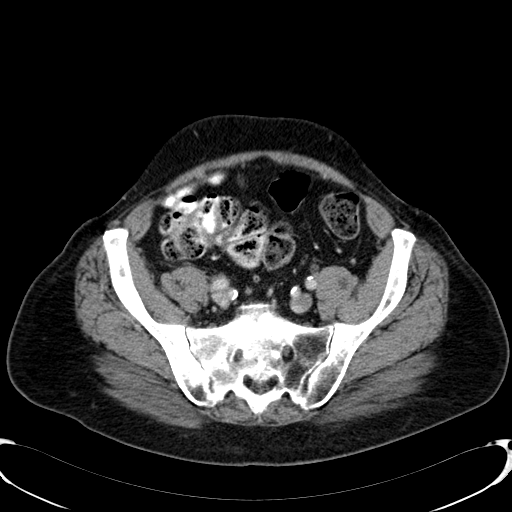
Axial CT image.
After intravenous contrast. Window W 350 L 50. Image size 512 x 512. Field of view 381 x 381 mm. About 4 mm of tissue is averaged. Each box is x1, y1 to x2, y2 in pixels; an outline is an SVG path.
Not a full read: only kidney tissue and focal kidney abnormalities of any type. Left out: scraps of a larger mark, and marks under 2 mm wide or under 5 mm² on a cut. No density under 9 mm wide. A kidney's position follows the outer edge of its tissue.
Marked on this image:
The slice lies below the level of the kidneys, by about 9 cm; no kidney tissue is cut.